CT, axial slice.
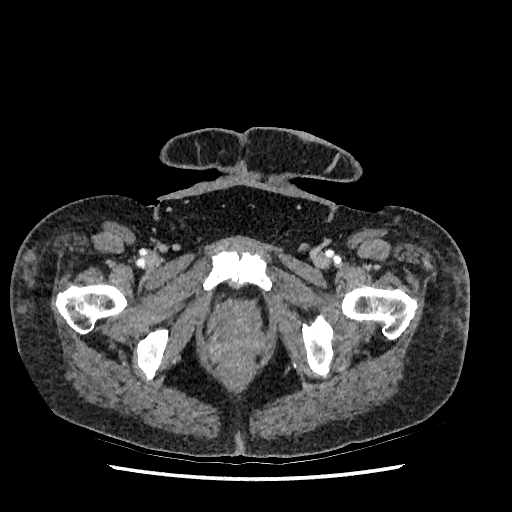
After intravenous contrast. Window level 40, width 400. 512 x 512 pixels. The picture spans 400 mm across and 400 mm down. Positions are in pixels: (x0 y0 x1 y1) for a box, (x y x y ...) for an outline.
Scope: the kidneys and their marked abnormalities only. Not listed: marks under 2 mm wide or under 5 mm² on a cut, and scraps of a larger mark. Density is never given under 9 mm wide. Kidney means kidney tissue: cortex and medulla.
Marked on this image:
This slice is roughly 16 cm below the level of the kidneys and shows no kidney.